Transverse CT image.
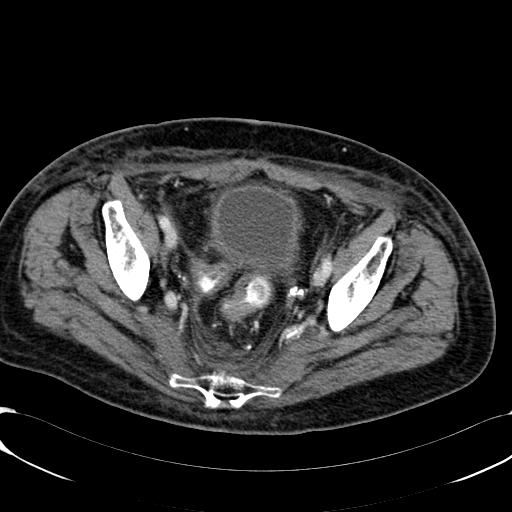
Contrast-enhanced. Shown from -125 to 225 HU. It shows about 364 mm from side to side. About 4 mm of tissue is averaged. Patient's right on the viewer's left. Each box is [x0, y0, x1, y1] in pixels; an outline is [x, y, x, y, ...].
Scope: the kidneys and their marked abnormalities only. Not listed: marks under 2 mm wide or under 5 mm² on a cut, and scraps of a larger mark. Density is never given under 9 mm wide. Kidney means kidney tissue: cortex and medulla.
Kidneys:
The slice lies below the level of the kidneys, by roughly 11 cm; no kidney tissue is cut.